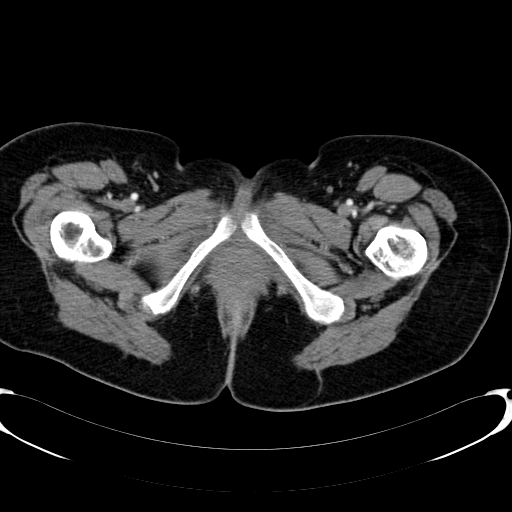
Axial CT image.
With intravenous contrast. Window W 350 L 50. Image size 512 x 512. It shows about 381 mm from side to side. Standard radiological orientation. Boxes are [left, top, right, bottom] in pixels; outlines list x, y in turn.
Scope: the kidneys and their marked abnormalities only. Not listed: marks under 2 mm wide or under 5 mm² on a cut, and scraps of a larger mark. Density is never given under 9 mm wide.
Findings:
No kidney is on this slice, which lies roughly 21 cm below the level of the kidneys.